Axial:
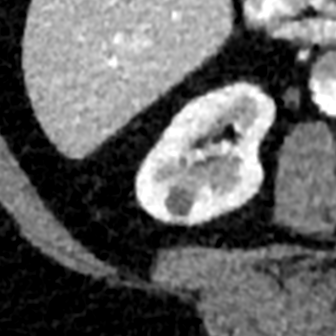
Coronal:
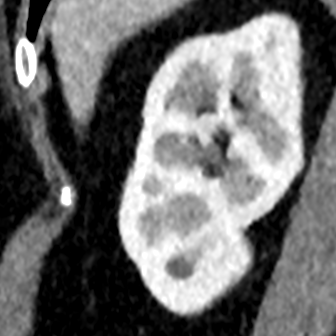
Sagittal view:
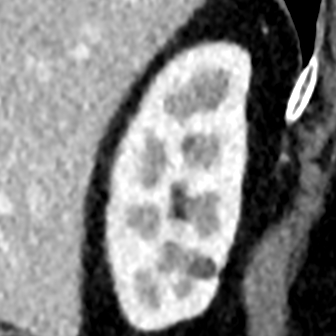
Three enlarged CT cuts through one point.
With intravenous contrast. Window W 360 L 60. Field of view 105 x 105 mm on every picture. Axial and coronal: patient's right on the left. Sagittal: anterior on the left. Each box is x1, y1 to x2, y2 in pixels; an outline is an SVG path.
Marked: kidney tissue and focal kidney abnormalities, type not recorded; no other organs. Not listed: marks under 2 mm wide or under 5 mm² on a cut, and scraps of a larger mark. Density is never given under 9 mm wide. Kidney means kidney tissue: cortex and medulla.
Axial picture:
Right kidney tissue: x1=132 y1=78 x2=281 y2=227, cut through its lower third.
The right kidney has a focal abnormality of 10 mm, posterolateral part, outline M172 186L184 187L186 189H191L194 191V203L192 205L188 215L186 216H174L170 213L167 207V197L169 195V189Z; about 25 HU inside, lower than the kidney tissue beside it (about 170 HU).
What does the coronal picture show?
The right renal parenchyma is at x1=115 y1=9 x2=308 y2=317.
5 mm focal abnormality of the right kidney, lateral middle third, at x1=159 y1=132 x2=179 y2=147.
The right kidney has a focal abnormality of 9 mm, lower third, outline M180 255L187 256L194 264V272L187 279L173 278L167 272V264L169 261L175 256Z.
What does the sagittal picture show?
Right kidney tissue: outline M210 46H231L240 49L248 55L251 62V76L246 95V165L241 185V206L238 223L221 271H217L215 264L205 256H188L185 260L187 264L186 273L190 278L207 279L215 273L220 275L216 290L206 309L195 315L186 317L169 327L147 330L135 324L125 311L121 292L114 275L109 247V224L107 217V208L112 194L111 169L115 158L126 143L133 122L153 89L159 71L198 47Z.
Focal abnormality of the right kidney, posterior lower third, 10 mm, outline M186 256H206L210 258L216 265L215 274L211 278L208 279H192L189 278L186 275V268L187 267L185 261Z.
Axial x1=165 y1=184 x2=196 y2=218, coronal x1=165 y1=253 x2=196 y2=281 and sagittal x1=183 y1=254 x2=218 y2=281 show the same focal abnormality: right kidney, posterolateral lower third, 8 x 10 x 8 mm (transverse x AP x craniocaudal).